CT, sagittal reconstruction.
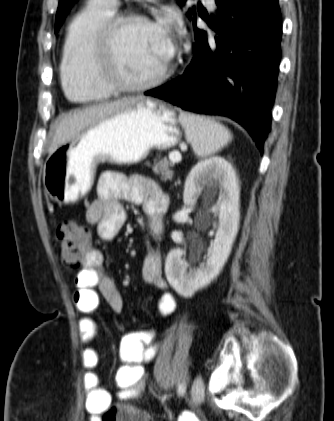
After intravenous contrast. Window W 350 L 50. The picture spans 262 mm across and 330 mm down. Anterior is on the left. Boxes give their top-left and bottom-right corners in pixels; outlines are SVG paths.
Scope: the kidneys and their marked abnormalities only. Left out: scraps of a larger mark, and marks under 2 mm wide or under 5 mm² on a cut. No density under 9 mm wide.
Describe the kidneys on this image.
Left kidney tissue: x1=163 y1=154 x2=242 y2=300.
The left kidney shows no marked lesion here.